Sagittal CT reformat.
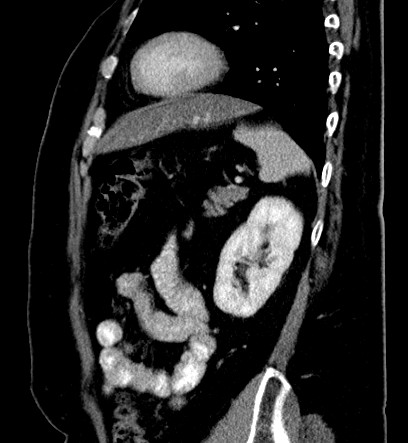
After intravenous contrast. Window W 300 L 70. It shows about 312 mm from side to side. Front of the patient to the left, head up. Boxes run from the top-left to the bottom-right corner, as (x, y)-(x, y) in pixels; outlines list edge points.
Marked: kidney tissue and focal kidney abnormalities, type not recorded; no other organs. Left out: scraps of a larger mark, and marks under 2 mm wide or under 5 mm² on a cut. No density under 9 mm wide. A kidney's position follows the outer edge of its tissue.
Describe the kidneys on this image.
The left renal parenchyma is at (212, 194)-(304, 320).
No abnormality is recorded in the left kidney on this cut.